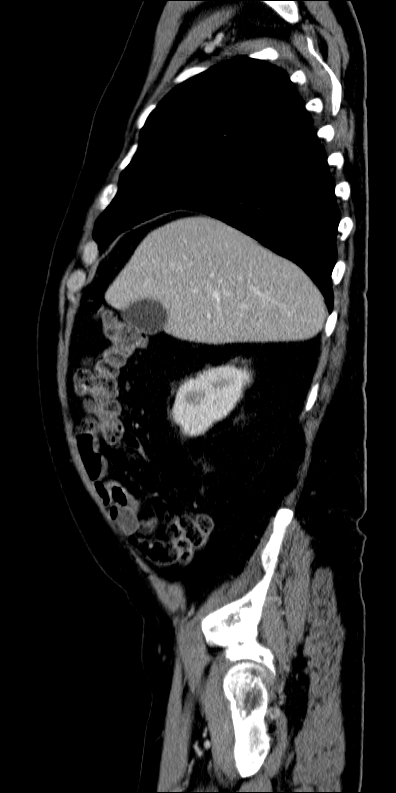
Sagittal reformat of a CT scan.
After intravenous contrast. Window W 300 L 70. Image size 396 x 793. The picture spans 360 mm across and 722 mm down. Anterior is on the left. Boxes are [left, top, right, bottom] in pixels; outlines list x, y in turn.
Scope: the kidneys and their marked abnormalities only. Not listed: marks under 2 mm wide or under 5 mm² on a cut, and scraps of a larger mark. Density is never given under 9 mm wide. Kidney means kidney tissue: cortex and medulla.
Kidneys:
Right kidney tissue: [171, 363, 255, 439].
No focal abnormality is marked in the right kidney on this image.